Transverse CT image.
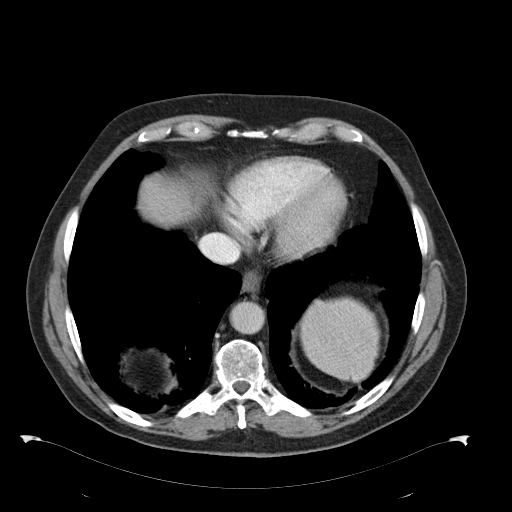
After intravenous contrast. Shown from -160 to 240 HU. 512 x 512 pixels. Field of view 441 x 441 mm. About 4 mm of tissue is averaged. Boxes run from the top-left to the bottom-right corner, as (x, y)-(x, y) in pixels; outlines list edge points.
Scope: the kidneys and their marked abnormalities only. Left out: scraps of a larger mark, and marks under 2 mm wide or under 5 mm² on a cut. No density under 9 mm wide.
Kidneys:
The slice lies above the level of the kidneys, by roughly 4 cm; no kidney tissue is cut.